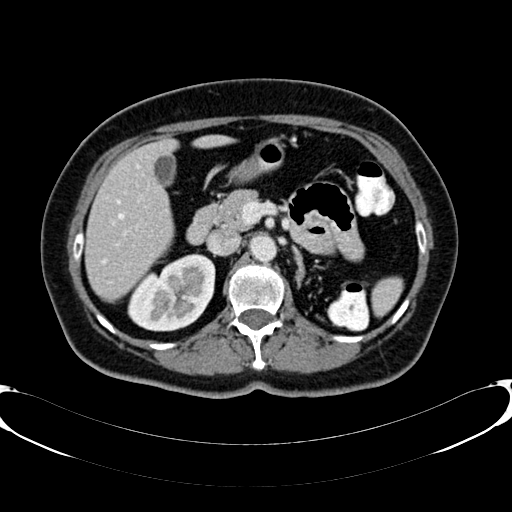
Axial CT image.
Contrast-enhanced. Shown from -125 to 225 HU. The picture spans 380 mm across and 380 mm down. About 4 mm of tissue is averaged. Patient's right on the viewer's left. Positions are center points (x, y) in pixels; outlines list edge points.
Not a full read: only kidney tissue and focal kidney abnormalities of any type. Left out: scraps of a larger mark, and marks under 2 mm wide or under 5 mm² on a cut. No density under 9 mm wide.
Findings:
Right kidney tissue: outline (192, 253) (205, 255) (213, 262) (216, 267) (214, 295) (201, 318) (194, 324) (175, 331) (151, 332) (136, 326) (129, 318) (128, 303) (135, 289) (140, 284) (141, 281) (150, 273) (156, 274) (159, 278) (160, 276) (161, 271) (165, 267) (180, 258), cut through its upper pole. The left kidney is not seen on this cut.
The right kidney shows no marked lesion here.